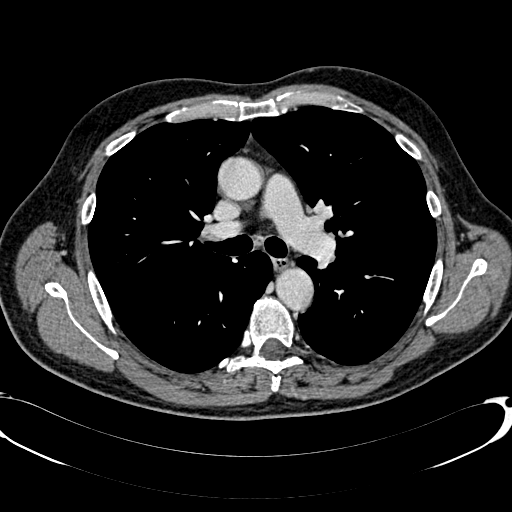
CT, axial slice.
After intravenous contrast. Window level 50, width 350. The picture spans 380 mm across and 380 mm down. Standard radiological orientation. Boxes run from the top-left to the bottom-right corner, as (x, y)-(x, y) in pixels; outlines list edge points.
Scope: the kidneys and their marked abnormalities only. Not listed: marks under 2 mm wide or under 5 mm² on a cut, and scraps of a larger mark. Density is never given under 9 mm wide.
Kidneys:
The slice lies above the level of the kidneys, by about 14 cm; no kidney tissue is cut.